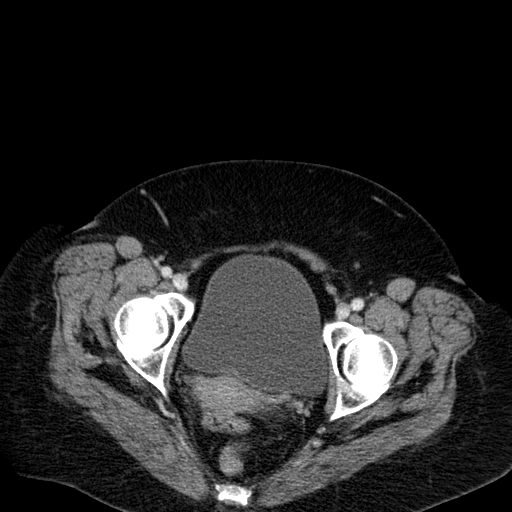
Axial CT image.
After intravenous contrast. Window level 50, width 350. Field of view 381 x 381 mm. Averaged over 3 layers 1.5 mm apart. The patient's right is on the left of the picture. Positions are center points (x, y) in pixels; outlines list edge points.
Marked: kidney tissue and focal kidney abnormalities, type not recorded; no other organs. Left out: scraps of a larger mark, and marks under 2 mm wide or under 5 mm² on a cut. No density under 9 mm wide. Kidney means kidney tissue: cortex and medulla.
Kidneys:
The slice lies below the level of the kidneys, by about 15 cm; no kidney tissue is cut.